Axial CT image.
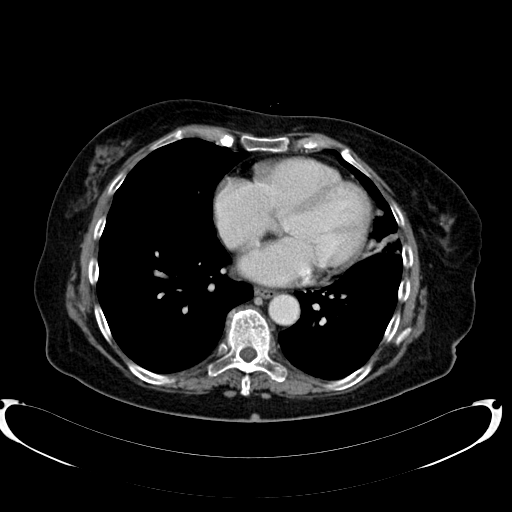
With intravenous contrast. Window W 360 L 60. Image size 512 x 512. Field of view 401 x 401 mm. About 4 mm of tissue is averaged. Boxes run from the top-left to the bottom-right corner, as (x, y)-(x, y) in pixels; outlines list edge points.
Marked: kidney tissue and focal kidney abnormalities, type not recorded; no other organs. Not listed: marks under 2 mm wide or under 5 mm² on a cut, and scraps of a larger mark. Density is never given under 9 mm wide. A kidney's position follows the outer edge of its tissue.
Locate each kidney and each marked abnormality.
No kidney is on this slice, which lies about 8 cm above the level of the kidneys.